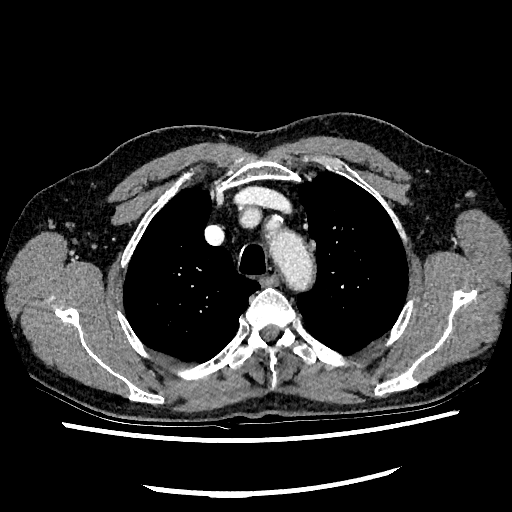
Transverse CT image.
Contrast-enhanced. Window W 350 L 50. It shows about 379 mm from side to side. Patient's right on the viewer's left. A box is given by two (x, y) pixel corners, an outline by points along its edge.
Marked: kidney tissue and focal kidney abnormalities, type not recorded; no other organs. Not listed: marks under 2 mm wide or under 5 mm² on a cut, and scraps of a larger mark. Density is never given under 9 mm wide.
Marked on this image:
No kidney is on this slice, which lies about 23 cm above the level of the kidneys.